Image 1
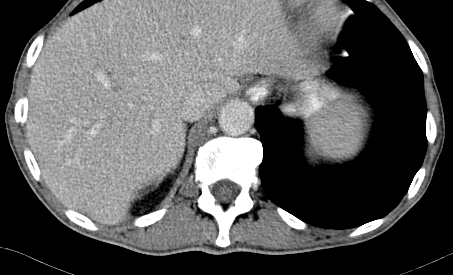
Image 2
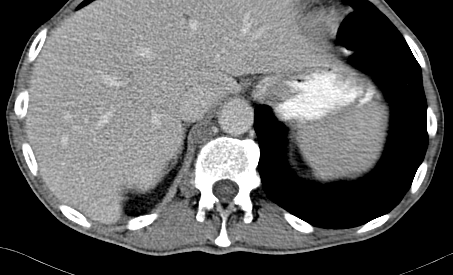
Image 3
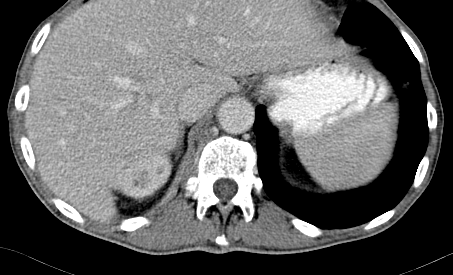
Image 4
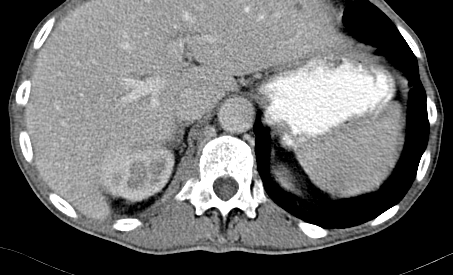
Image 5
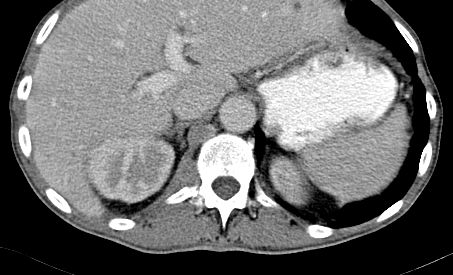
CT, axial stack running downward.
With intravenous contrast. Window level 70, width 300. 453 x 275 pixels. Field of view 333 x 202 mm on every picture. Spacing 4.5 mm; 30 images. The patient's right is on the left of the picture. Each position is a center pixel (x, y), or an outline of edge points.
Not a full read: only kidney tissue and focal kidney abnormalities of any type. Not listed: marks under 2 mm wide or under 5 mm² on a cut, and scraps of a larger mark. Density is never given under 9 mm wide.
The right kidney comes into view on image 2. Left kidney: first seen on image 4. On image 4, right kidney center (137, 173) and left kidney center (285, 178). No abnormality is marked on images 1 to 5.
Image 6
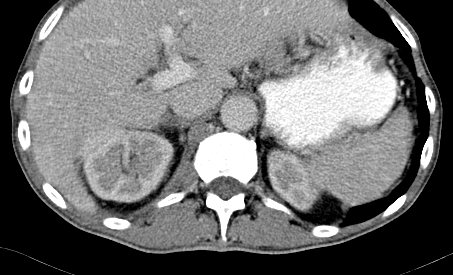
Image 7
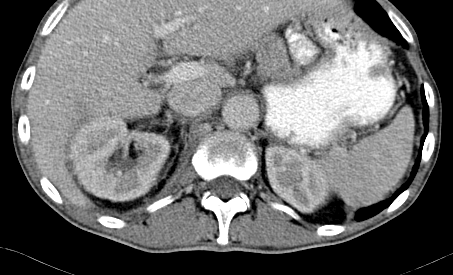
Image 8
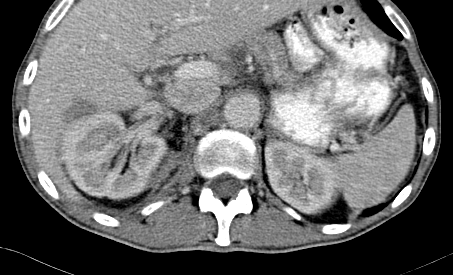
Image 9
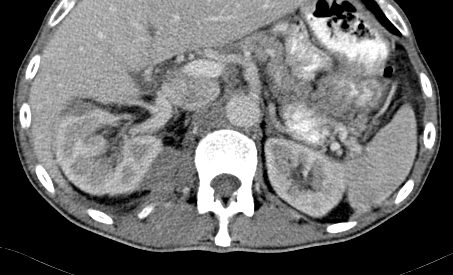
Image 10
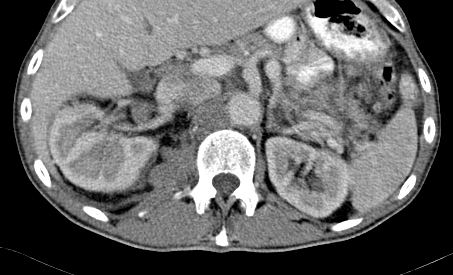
Image 8: right kidney center (114, 152) and left kidney center (301, 177). An abnormality on the right continues beyond image 10.
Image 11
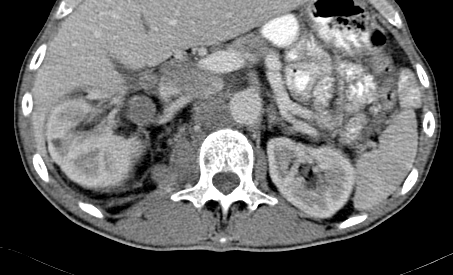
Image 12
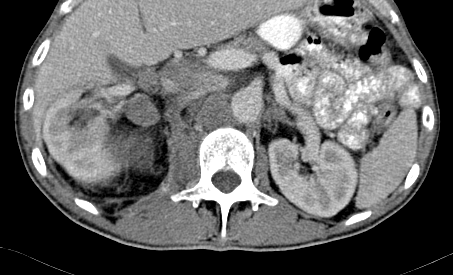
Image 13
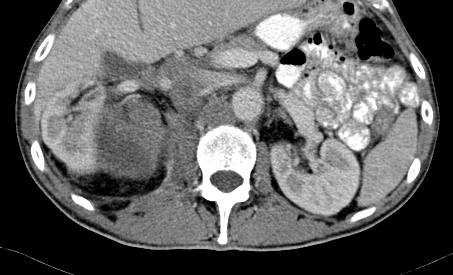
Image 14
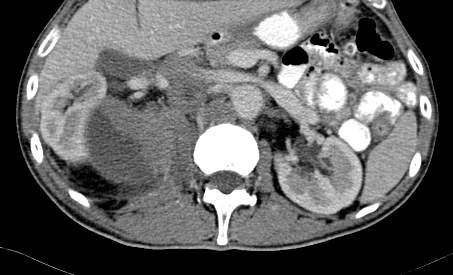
Image 13: right kidney center (73, 123) and left kidney center (315, 177). 8 x 7 mm abnormality of the right kidney, on images 10 to 11, widest on image 11 at center (56, 142).
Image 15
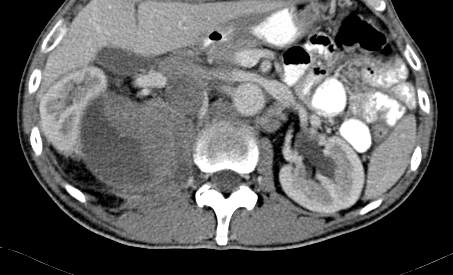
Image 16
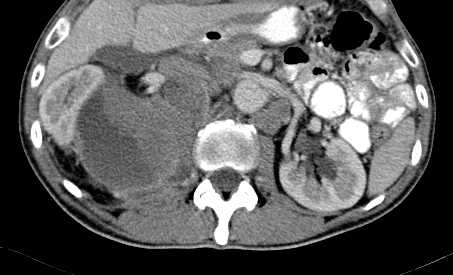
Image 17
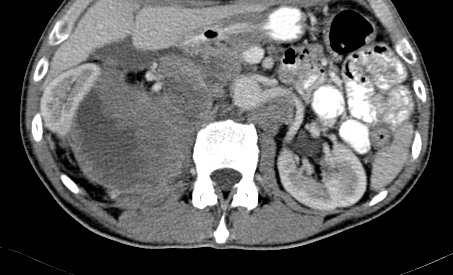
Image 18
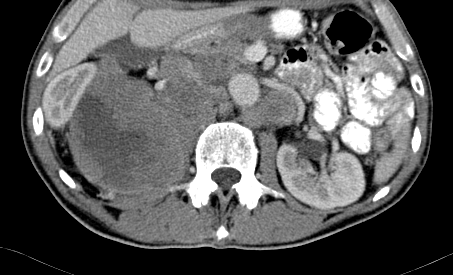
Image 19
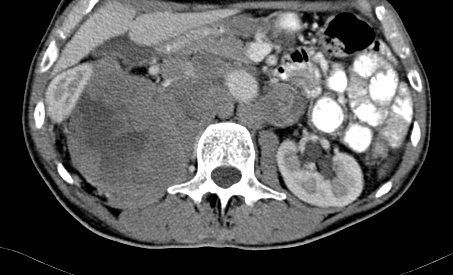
Image 18: right kidney center (71, 95) and left kidney center (321, 177). Images 15 to 19: no abnormality recorded.
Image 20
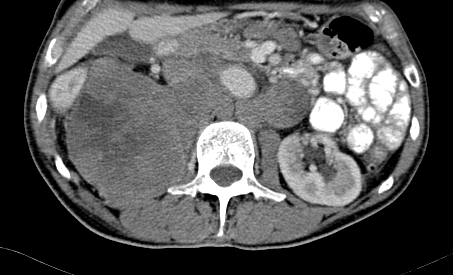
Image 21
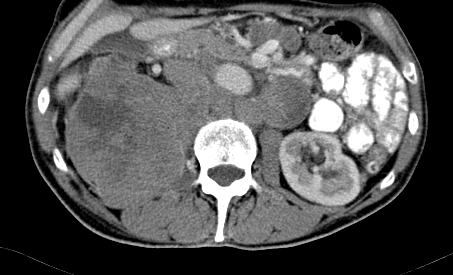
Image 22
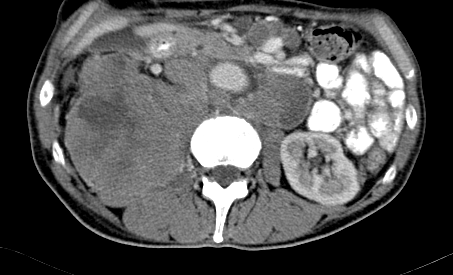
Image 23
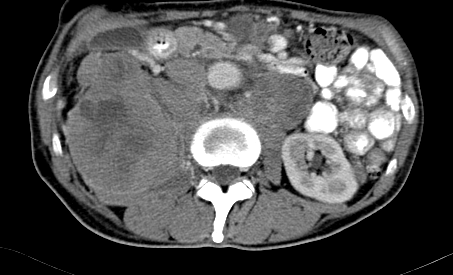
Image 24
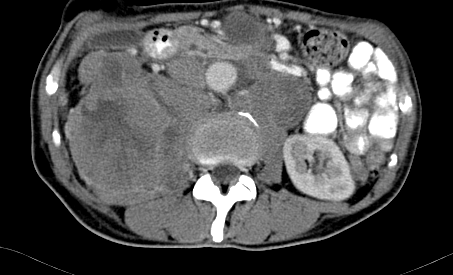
Image 20: right kidney center (69, 89) and left kidney center (320, 172). Images 20 to 24: no abnormality recorded. Right kidney: last seen on image 21.
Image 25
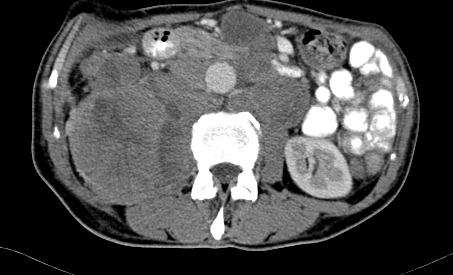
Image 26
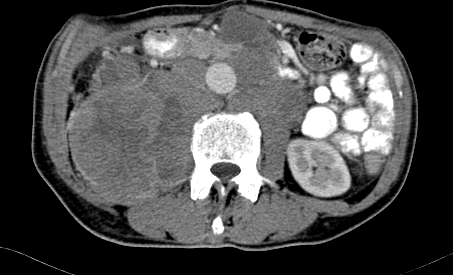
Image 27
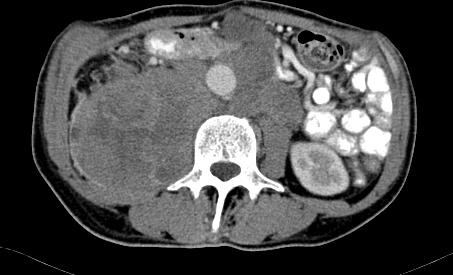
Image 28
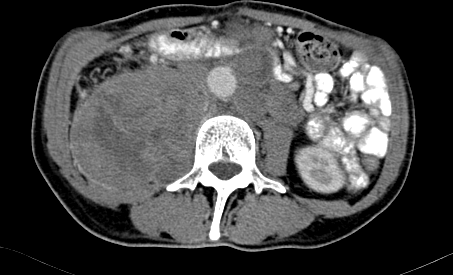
On image 26, left kidney center (319, 167). Images 25 to 28: no abnormality recorded.
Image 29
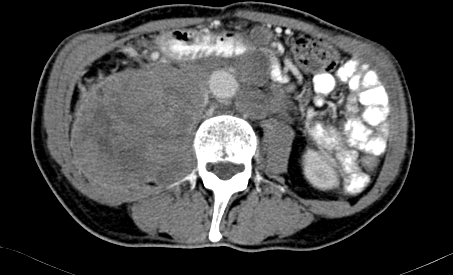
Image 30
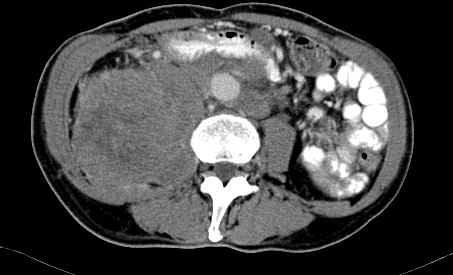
Image 29: left kidney center (321, 170). No abnormality is marked on images 29 to 30. Left kidney: last seen on image 30.
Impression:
The right kidney has about 180 mL of tissue and one marked abnormality.
Left kidney: about 12 cm long, about 200 mL of kidney tissue, no marked abnormalities.